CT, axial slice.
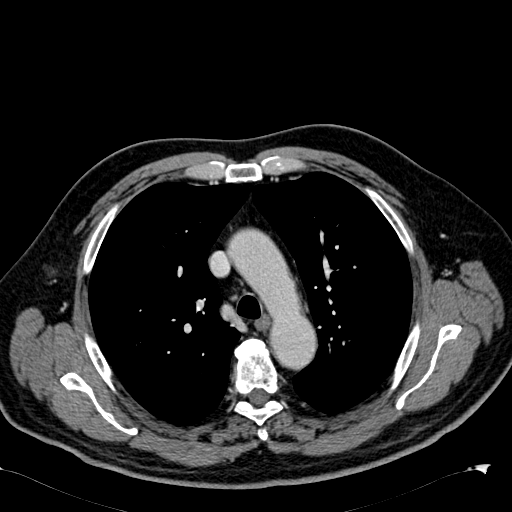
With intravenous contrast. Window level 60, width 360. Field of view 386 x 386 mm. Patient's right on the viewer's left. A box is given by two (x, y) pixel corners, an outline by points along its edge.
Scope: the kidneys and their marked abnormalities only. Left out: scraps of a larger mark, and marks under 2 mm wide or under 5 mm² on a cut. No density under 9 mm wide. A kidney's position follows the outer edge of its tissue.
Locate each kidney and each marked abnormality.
The slice lies above the level of the kidney, by roughly 22 cm; no kidney tissue is cut.